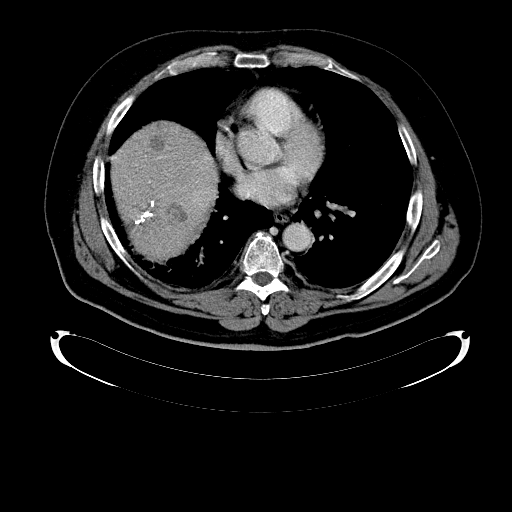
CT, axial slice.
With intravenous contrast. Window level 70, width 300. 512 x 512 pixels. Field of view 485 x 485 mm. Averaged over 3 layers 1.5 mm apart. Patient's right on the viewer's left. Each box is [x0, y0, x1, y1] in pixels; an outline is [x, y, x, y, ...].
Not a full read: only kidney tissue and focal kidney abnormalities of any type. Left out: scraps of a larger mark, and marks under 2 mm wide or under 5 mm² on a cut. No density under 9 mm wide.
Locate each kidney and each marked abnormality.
The slice lies above the level of the kidneys, by about 11 cm; no kidney tissue is cut.